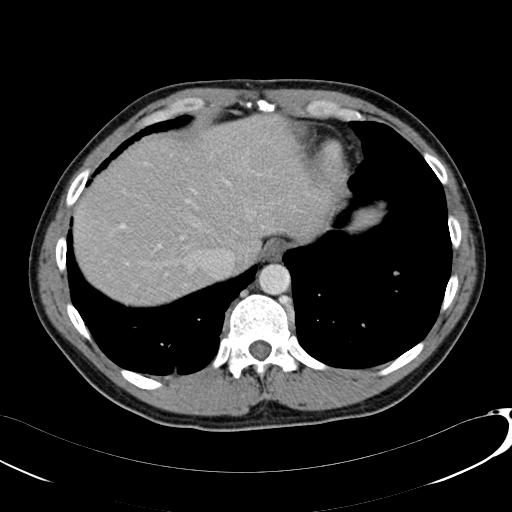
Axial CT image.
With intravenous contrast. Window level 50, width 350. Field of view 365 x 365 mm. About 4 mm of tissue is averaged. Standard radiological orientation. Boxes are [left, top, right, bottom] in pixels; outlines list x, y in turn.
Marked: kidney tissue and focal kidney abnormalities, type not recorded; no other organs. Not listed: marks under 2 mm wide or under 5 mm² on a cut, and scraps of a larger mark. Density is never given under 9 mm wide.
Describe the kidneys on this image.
The slice lies above the level of the kidneys, by roughly 4 cm; no kidney tissue is cut.